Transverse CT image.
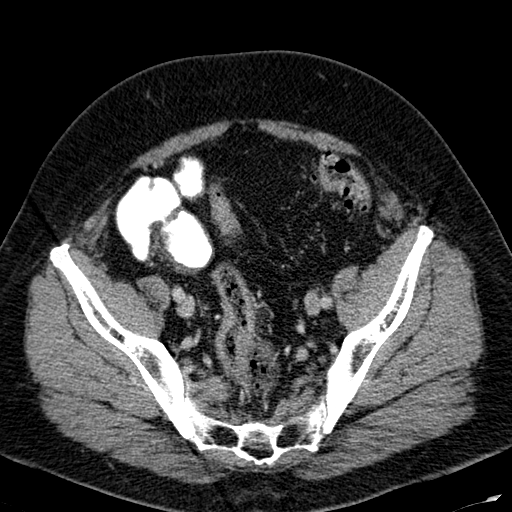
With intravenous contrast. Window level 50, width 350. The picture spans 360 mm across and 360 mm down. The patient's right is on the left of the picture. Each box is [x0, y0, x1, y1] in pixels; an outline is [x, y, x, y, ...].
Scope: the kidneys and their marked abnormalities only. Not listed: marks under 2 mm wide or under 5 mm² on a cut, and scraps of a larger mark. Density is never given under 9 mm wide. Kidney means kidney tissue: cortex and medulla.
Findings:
The slice lies below the level of the kidneys, by about 12 cm; no kidney tissue is cut.